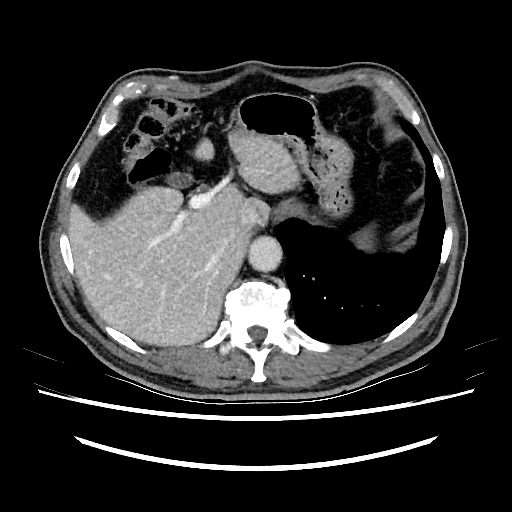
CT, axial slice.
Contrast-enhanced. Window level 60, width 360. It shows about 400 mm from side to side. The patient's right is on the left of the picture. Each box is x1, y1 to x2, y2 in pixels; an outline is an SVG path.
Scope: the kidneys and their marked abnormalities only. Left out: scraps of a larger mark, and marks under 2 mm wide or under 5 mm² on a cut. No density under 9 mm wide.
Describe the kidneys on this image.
This slice is less than 3 cm above the level of the kidneys and shows no kidney.